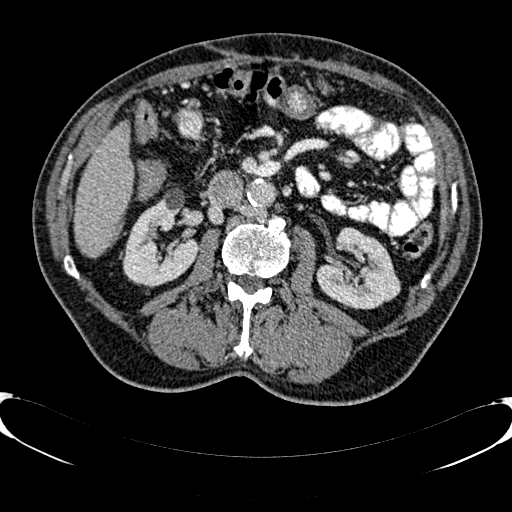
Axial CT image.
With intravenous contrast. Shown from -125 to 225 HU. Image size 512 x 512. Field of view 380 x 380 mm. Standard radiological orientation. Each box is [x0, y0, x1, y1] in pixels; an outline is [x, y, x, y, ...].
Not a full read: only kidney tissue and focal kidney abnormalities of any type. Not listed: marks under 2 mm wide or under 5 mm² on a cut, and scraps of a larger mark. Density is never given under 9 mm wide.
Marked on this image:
Right kidney tissue: outline [165, 196, 167, 207, 170, 210, 179, 211, 167, 229, 161, 230, 159, 228, 155, 231, 154, 241, 157, 245, 157, 250, 154, 256, 155, 260, 158, 263, 162, 263, 171, 256, 173, 249, 176, 245, 187, 239, 192, 239, 197, 242, 199, 247, 197, 258, 178, 278, 172, 281, 165, 282, 157, 286, 138, 284, 129, 279, 125, 275, 124, 270, 125, 251, 129, 236, 138, 218, 157, 202, 161, 201], cut through its middle third. Left kidney tissue: [315, 226, 403, 312]; the slice crosses its middle third.
The right kidney has a focal lesion of 17 by 16 mm, anterior part, at [164, 188, 186, 211]; attenuation near 5 HU, close to water in density, lower than the kidney tissue beside it (about 130 HU).
No focal abnormality is marked in the left kidney on this image.